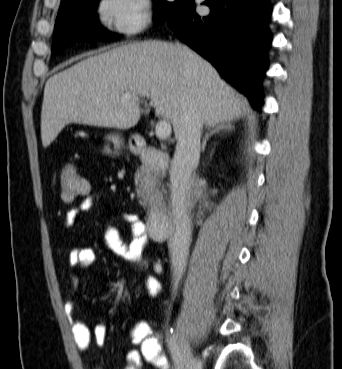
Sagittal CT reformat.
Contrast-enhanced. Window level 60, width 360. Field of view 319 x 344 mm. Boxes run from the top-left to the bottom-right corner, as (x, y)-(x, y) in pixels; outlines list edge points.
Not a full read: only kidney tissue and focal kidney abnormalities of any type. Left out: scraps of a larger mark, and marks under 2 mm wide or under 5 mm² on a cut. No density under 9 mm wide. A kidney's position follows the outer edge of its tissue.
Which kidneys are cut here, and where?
Right kidney (184, 177)-(203, 201).
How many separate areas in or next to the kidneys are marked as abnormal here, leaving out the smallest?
One.
Right renal lesion, at (199, 176)-(207, 193); seen only at its margin on this cut.